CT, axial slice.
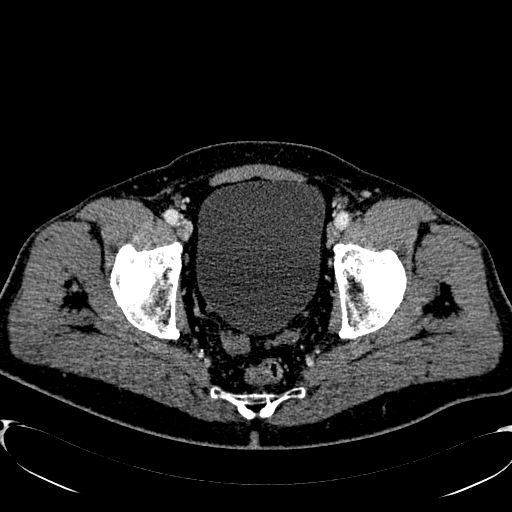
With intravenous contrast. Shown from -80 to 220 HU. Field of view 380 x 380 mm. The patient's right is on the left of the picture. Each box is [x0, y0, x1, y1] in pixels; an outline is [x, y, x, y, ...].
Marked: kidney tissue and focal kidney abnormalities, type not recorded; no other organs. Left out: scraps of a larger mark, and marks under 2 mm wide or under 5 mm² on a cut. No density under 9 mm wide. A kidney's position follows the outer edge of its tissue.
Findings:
This slice is about 16 cm below the level of the kidney and shows no kidney.